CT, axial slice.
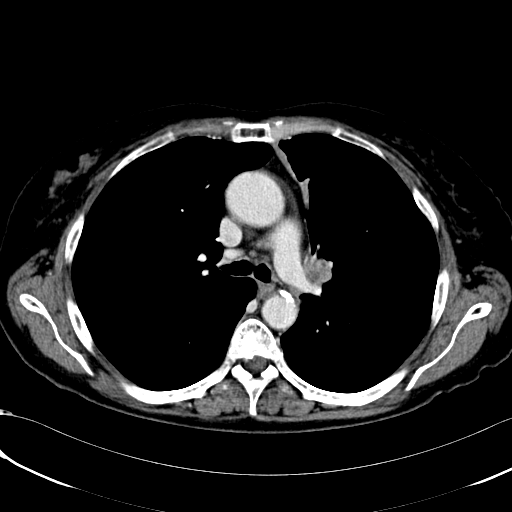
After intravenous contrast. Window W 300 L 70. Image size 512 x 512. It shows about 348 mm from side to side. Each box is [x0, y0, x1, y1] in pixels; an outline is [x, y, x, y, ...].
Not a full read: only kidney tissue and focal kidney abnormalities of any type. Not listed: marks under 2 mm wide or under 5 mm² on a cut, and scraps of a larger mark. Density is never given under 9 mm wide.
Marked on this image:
The slice lies above the level of the kidneys, by about 17 cm; no kidney tissue is cut.